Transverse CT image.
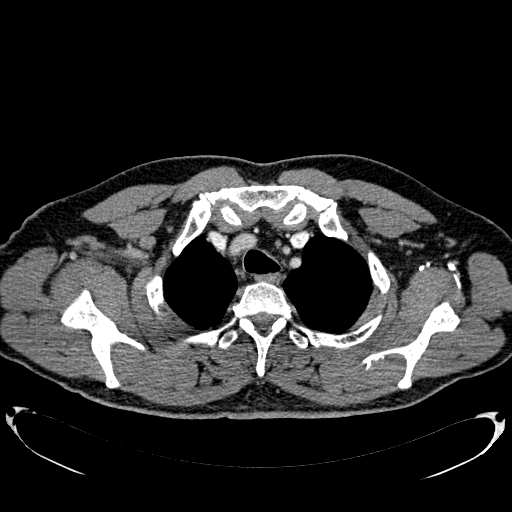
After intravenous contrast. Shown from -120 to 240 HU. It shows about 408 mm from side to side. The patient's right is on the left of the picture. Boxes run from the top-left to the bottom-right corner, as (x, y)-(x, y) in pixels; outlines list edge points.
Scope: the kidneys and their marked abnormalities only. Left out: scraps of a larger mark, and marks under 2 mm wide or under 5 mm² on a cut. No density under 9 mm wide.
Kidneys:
This slice is about 28 cm above the level of the kidneys and shows no kidney.